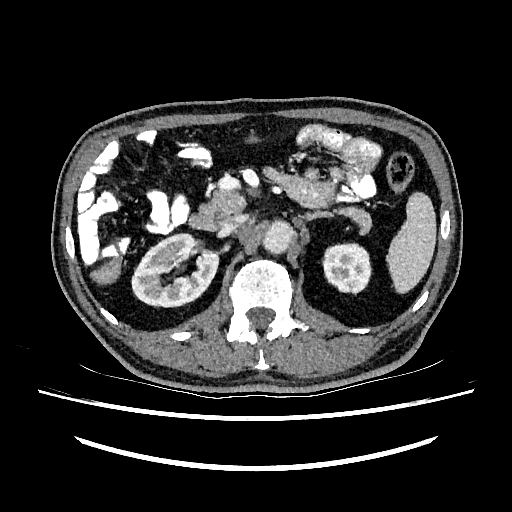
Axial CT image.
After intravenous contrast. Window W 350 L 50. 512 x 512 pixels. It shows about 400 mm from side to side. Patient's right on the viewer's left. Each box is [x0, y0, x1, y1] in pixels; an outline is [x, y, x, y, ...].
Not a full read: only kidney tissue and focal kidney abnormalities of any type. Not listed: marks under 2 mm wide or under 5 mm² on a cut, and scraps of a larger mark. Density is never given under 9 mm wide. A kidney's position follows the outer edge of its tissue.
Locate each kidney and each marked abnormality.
Right kidney tissue: outline [176, 234, 189, 234, 193, 236, 200, 243, 200, 247, 186, 255, 176, 263, 171, 264, 167, 270, 161, 274, 162, 283, 165, 286, 166, 286, 177, 278, 189, 277, 193, 273, 200, 270, 201, 248, 206, 251, 215, 252, 219, 256, 219, 267, 216, 272, 216, 276, 202, 295, 188, 304, 178, 308, 155, 308, 154, 306, 149, 306, 145, 303, 142, 303, 137, 299, 133, 292, 132, 276, 134, 274, 134, 270, 141, 259, 151, 248, 153, 248, 168, 237]; the slice crosses its mid portion. Left kidney tissue: outline [348, 243, 355, 243, 364, 246, 370, 254, 371, 281, 362, 292, 358, 293, 342, 292, 338, 288, 328, 283, 326, 281, 322, 265, 322, 256, 327, 248, 336, 244], cut through its upper pole.
No focal abnormality is recorded in either kidney on this cut.